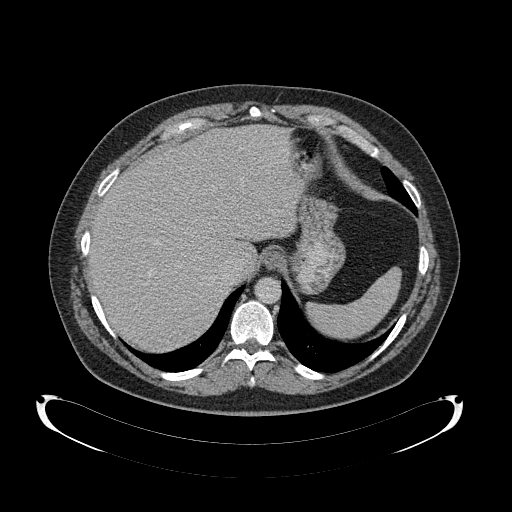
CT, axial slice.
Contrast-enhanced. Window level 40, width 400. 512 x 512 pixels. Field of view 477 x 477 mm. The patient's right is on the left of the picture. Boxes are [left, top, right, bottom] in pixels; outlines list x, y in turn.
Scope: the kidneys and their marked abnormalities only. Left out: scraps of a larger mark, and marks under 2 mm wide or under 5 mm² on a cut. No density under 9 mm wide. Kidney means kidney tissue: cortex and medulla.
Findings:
No kidney is on this slice, which lies about 5 cm above the level of the kidneys.